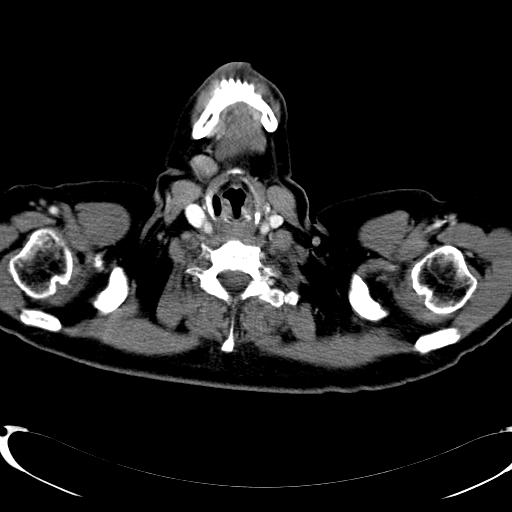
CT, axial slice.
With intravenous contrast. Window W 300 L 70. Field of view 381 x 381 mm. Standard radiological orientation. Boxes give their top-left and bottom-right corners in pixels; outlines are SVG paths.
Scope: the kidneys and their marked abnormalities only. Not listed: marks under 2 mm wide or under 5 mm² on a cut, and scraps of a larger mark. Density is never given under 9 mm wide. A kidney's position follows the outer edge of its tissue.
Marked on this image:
The slice lies above the level of the kidneys, by about 27 cm; no kidney tissue is cut.